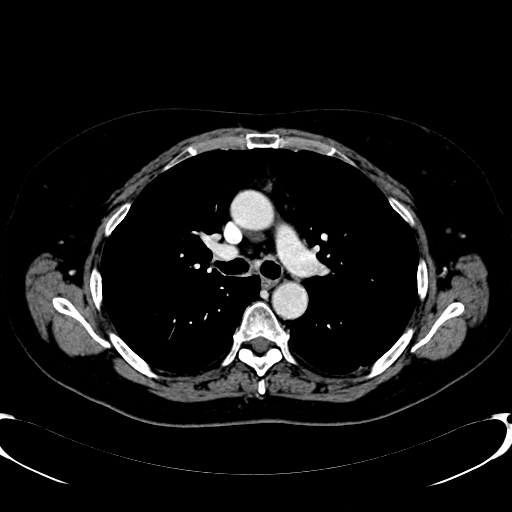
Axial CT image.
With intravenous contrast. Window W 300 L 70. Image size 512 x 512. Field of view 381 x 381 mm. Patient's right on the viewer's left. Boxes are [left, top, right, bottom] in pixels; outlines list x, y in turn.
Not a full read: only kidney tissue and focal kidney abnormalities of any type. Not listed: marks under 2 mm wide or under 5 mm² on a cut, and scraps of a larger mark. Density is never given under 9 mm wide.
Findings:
No kidney is on this slice, which lies about 16 cm above the level of the kidney.